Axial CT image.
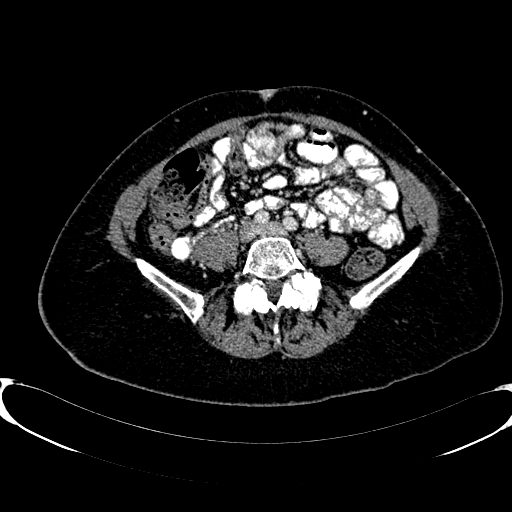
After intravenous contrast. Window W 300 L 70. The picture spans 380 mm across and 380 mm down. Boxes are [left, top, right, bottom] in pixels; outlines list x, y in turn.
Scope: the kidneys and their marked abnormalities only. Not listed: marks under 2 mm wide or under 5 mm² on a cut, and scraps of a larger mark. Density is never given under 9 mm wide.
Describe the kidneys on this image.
The slice lies below the level of the kidneys, by roughly 4 cm; no kidney tissue is cut.